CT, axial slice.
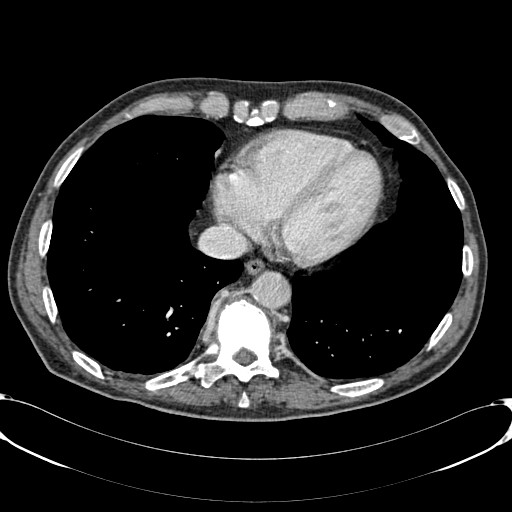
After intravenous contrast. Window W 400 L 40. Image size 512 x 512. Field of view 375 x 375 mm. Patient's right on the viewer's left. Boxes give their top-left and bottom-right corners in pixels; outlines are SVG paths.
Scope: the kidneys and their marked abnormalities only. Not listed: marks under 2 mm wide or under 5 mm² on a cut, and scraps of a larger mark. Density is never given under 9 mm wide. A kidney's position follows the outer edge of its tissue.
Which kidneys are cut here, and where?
No kidney is on this slice, which lies about 7 cm above the level of the kidneys.
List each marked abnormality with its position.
None.